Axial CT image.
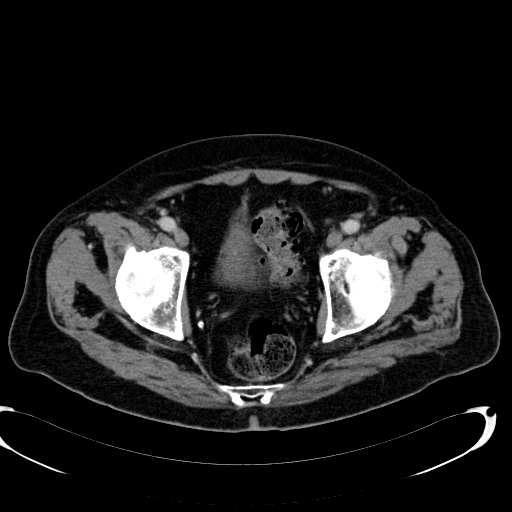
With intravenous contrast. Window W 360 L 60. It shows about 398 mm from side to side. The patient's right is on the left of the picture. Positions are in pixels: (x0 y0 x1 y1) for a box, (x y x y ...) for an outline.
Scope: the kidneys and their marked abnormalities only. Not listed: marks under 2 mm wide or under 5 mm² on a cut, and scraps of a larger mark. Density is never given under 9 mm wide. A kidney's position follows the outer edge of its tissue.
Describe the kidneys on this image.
No kidney is on this slice, which lies about 17 cm below the level of the kidneys.